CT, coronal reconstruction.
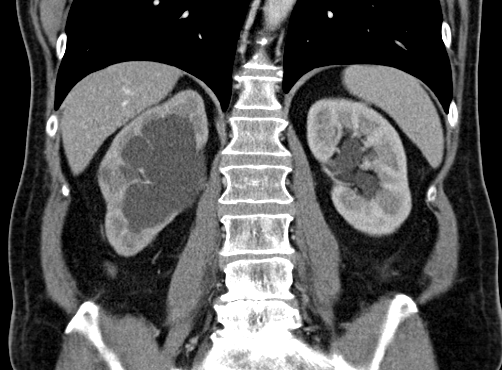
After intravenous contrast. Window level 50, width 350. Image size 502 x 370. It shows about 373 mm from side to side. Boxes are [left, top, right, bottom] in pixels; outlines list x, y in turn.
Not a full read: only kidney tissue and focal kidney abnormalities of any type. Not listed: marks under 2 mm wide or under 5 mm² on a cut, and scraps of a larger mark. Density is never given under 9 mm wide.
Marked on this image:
Right kidney tissue: outline [181, 90, 192, 90, 200, 96, 204, 104, 205, 115, 208, 124, 208, 136, 206, 140, 204, 142, 201, 142, 198, 145, 195, 128, 188, 121, 182, 118, 174, 115, 169, 115, 145, 127, 142, 133, 123, 152, 120, 160, 120, 164, 123, 170, 128, 174, 131, 179, 129, 190, 126, 194, 122, 205, 123, 215, 127, 223, 133, 229, 139, 230, 147, 228, 156, 223, 169, 220, 168, 225, 141, 251, 132, 255, 123, 255, 108, 240, 105, 227, 105, 220, 107, 216, 107, 202, 100, 191, 98, 180, 102, 177, 105, 180, 109, 181, 110, 172, 105, 169, 104, 169, 101, 172, 99, 164, 108, 152, 114, 139, 123, 127, 148, 109, 163, 103]. The left renal parenchyma is at [306, 96, 414, 238].
Right renal lesion, at [97, 168, 111, 183]; only its edge is cut here.
No focal abnormality is marked in the left kidney on this image.